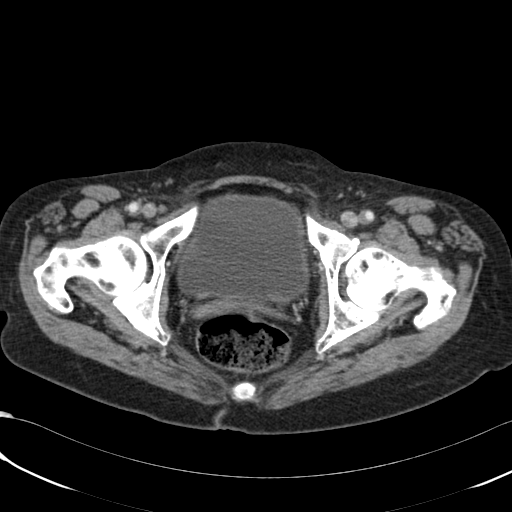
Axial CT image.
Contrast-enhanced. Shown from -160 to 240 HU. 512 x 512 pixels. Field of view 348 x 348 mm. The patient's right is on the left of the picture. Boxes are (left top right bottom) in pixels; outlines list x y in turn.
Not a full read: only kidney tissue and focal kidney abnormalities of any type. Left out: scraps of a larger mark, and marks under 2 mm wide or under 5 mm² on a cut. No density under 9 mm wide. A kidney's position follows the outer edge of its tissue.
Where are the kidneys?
This slice is roughly 16 cm below the level of the kidneys and shows no kidney.
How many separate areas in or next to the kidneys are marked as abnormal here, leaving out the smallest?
None.